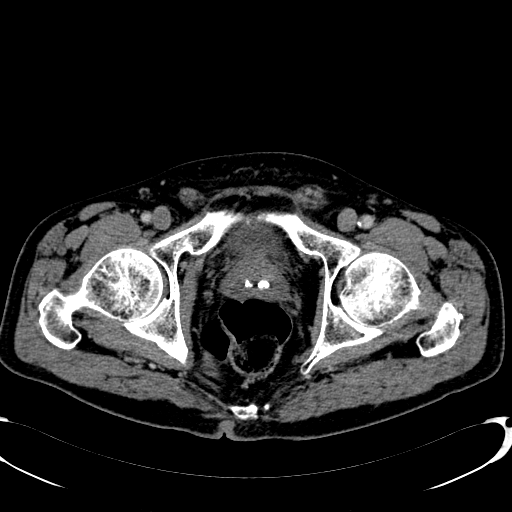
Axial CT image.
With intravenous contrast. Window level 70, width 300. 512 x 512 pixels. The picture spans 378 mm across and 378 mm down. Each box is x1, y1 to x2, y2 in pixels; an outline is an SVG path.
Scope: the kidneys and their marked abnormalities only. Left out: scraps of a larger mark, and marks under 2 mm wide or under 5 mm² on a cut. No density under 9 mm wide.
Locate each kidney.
This slice is roughly 15 cm below the level of the kidneys and shows no kidney.
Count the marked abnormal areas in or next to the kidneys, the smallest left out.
None.